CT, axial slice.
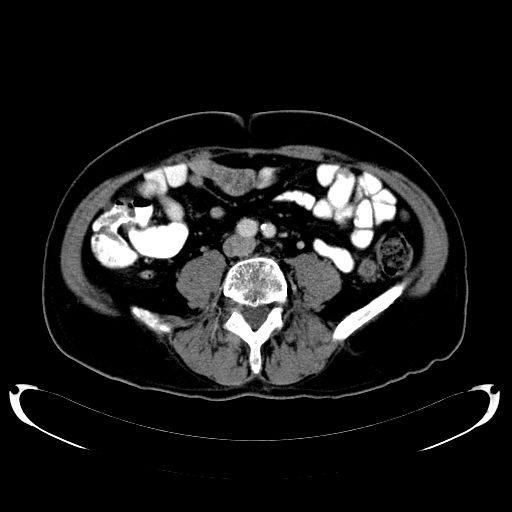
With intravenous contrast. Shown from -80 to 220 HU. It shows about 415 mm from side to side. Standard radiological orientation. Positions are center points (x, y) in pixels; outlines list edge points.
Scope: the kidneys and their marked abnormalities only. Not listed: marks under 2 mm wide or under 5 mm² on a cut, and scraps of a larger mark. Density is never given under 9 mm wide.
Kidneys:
This slice is about 3 cm below the level of the kidneys and shows no kidney.